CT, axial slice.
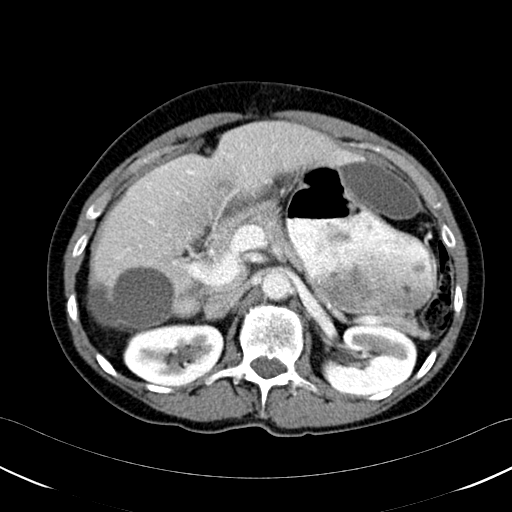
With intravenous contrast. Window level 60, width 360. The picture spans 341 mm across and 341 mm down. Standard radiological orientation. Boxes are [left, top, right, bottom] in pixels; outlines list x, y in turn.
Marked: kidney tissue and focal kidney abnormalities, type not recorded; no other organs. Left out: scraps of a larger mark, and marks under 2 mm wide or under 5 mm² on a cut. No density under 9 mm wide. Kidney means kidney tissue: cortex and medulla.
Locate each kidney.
Right kidney tissue: outline [179, 327, 211, 327, 218, 334, 220, 332, 222, 336, 222, 351, 214, 365, 202, 377, 179, 386, 157, 385, 154, 382, 146, 381, 145, 379, 134, 373, 128, 367, 125, 361, 125, 352, 130, 342, 135, 337, 148, 331, 172, 329]. Left kidney tissue: outline [362, 326, 379, 326, 402, 333, 412, 342, 415, 348, 416, 361, 409, 377, 403, 383, 398, 384, 395, 387, 385, 389, 374, 395, 343, 393, 327, 379, 326, 374, 327, 364, 337, 364, 335, 366, 337, 367, 351, 367, 362, 371, 369, 367, 370, 357, 372, 355, 368, 352, 351, 350, 347, 347, 345, 343, 345, 333, 349, 329, 348, 328, 356, 328], at the level of its interpolar region.
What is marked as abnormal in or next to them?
No focal abnormality is marked in either kidney on this image.